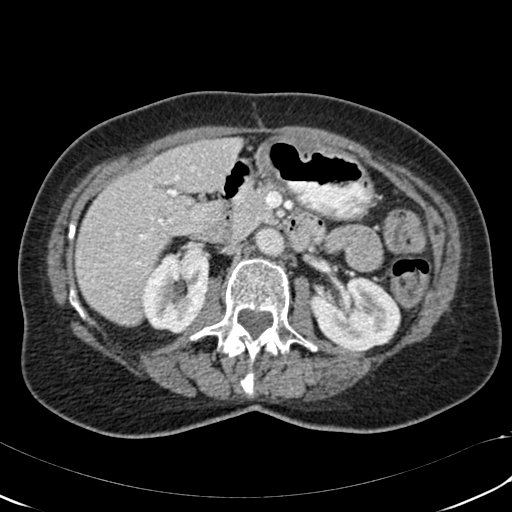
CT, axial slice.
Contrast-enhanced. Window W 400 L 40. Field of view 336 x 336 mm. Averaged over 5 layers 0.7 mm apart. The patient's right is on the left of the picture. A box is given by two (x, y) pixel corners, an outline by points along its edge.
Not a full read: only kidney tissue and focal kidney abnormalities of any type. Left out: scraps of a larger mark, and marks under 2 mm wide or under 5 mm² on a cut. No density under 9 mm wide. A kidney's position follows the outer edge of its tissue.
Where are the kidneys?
Right kidney tissue: (139, 246)-(211, 336). Left kidney (309, 276)-(403, 353), cut through its middle third.
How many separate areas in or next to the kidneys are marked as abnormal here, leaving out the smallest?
None.
No focal abnormality is marked in either kidney on this image.